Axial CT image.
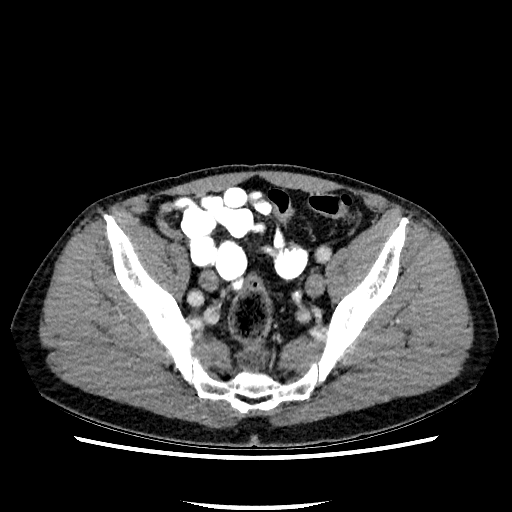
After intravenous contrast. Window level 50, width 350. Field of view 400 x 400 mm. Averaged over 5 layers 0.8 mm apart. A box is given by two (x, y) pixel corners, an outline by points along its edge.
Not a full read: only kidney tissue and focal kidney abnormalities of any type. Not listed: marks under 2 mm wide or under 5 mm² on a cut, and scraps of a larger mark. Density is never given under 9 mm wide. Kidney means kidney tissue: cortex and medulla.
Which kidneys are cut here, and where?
No kidney is on this slice, which lies about 13 cm below the level of the kidneys.
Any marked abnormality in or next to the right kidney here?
No.
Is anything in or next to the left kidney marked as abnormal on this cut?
No.